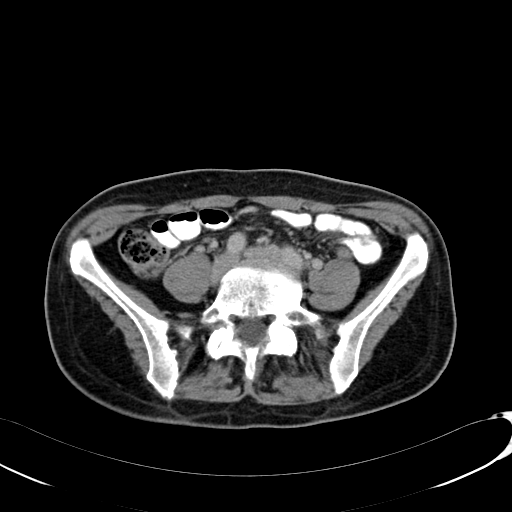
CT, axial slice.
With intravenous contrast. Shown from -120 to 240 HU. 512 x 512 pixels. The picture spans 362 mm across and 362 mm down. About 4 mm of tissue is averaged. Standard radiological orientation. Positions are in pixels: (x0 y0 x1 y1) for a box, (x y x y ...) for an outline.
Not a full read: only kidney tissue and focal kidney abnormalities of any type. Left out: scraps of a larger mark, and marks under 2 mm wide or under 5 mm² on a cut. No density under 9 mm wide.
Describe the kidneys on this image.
No kidney is on this slice, which lies about 6 cm below the level of the kidneys.